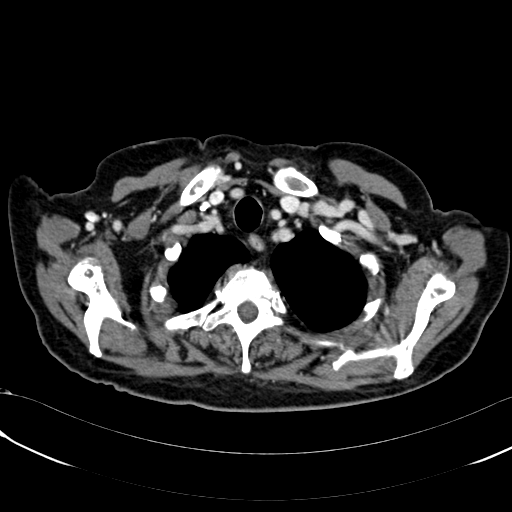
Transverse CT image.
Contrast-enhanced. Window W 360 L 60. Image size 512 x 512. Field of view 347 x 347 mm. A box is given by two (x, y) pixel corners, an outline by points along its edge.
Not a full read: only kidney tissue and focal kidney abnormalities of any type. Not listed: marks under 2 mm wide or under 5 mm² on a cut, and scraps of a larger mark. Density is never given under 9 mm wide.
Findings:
This slice is roughly 20 cm above the level of the kidneys and shows no kidney.